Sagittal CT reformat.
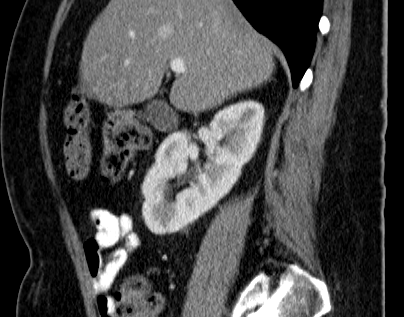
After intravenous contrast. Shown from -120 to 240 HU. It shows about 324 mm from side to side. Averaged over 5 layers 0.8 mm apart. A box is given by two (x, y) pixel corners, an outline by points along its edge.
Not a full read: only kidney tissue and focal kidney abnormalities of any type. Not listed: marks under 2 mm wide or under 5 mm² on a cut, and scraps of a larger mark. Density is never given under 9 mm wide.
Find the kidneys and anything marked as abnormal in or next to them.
Right kidney (139, 98)-(265, 238).
No focal abnormality is marked in the right kidney on this image.